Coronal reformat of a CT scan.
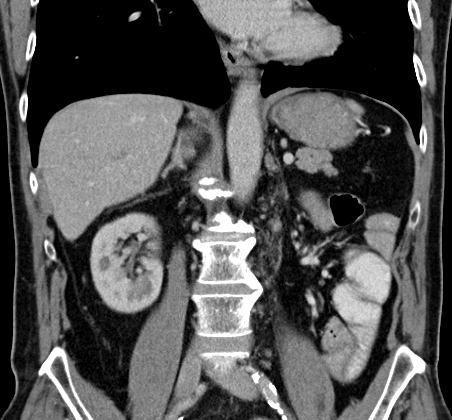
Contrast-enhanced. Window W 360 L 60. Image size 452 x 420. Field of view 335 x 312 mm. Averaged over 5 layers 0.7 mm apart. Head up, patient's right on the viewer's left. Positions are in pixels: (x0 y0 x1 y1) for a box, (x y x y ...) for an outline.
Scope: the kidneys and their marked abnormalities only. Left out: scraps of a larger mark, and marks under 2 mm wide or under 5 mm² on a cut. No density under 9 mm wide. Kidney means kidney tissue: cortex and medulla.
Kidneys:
Right kidney (88 211 165 315). The left kidney is absent.